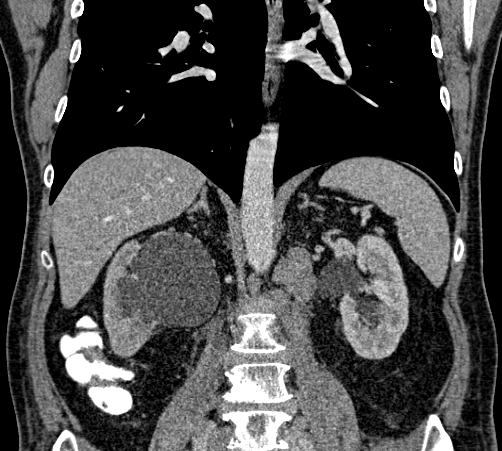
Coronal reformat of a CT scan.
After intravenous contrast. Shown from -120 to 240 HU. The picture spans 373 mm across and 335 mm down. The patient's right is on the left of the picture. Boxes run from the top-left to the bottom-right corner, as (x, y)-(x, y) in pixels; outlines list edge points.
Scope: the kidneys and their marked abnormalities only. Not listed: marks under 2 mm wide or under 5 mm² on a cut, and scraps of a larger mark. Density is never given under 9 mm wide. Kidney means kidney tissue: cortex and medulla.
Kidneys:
Right kidney tissue: outline (131, 240) (137, 241) (139, 250) (119, 282) (117, 301) (131, 316) (144, 321) (148, 325) (150, 323) (155, 325) (149, 333) (148, 338) (141, 348) (132, 356) (124, 357) (118, 355) (111, 346) (109, 332) (103, 323) (103, 295) (106, 276) (111, 261) (115, 254). Left kidney tissue: outline (363, 236) (381, 237) (390, 245) (401, 267) (405, 286) (408, 291) (408, 326) (402, 335) (397, 349) (390, 356) (384, 359) (369, 360) (362, 358) (355, 352) (348, 342) (342, 326) (342, 314) (340, 312) (340, 302) (343, 298) (347, 300) (355, 300) (358, 303) (362, 319) (368, 326) (374, 327) (379, 322) (379, 318) (376, 312) (376, 306) (379, 301) (374, 293) (368, 288) (370, 284) (370, 280) (374, 277) (371, 274) (361, 269) (358, 265) (358, 257) (356, 255) (356, 246) (358, 244) (358, 241).
No focal abnormality is marked in either kidney on this image.